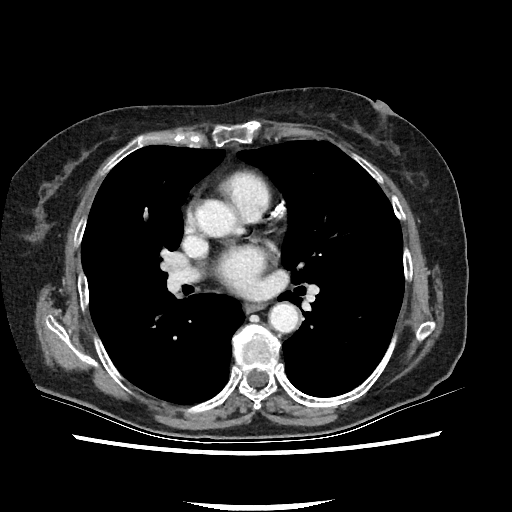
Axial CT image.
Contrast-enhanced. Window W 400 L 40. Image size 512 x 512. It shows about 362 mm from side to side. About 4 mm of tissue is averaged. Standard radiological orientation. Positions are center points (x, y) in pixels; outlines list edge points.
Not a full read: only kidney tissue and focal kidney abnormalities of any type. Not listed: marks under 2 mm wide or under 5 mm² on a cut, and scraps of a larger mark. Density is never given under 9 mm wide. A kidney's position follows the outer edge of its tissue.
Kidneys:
The slice lies above the level of the kidneys, by about 13 cm; no kidney tissue is cut.